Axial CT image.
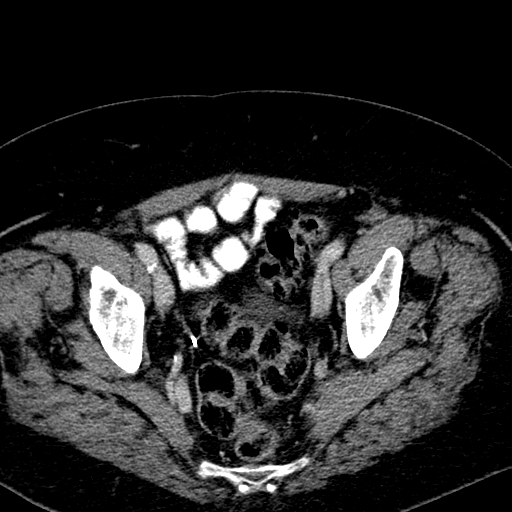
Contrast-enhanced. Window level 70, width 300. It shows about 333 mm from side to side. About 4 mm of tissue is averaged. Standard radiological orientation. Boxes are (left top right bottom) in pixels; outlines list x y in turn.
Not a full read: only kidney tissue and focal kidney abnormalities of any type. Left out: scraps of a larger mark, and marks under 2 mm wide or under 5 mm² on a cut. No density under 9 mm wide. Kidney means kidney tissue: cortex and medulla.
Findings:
This slice is about 12 cm below the level of the kidneys and shows no kidney.